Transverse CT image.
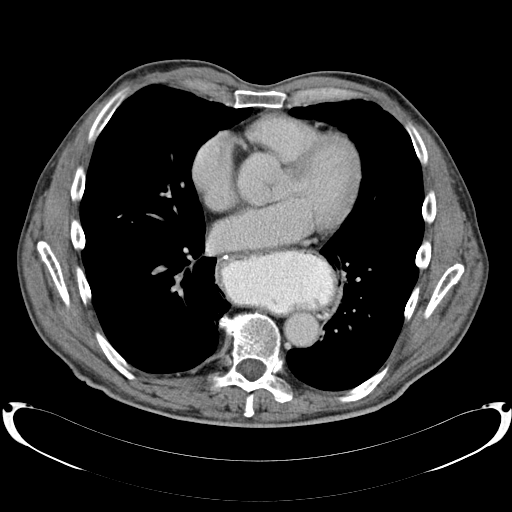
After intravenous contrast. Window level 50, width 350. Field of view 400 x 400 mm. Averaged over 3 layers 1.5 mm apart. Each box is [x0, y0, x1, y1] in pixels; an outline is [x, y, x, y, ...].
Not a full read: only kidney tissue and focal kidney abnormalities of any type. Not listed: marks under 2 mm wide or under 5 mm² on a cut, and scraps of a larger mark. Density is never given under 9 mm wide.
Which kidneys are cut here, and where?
No kidney is on this slice, which lies roughly 5 cm above the level of the kidneys.
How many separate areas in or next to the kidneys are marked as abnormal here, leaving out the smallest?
None.